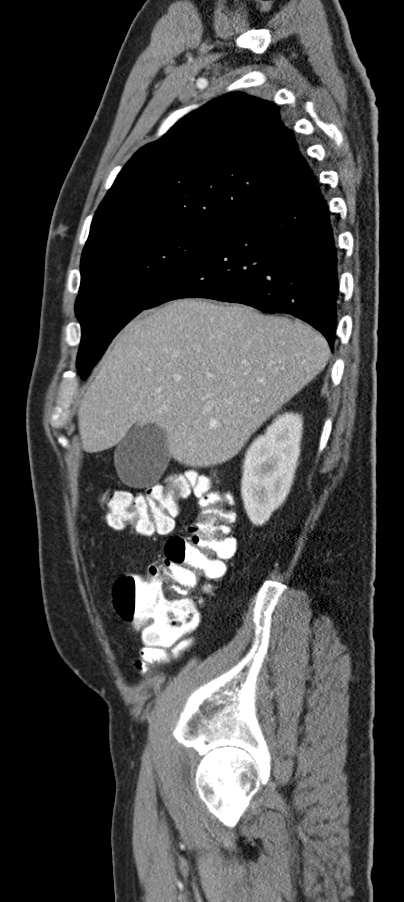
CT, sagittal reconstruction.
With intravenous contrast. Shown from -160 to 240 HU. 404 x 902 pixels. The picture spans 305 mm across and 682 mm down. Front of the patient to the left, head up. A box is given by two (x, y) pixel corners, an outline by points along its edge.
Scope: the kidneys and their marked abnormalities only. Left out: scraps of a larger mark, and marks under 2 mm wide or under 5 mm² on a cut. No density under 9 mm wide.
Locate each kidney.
The right renal parenchyma is at (239, 410)-(305, 527).
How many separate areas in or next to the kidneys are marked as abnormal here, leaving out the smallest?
None.
The right kidney shows no marked lesion here.